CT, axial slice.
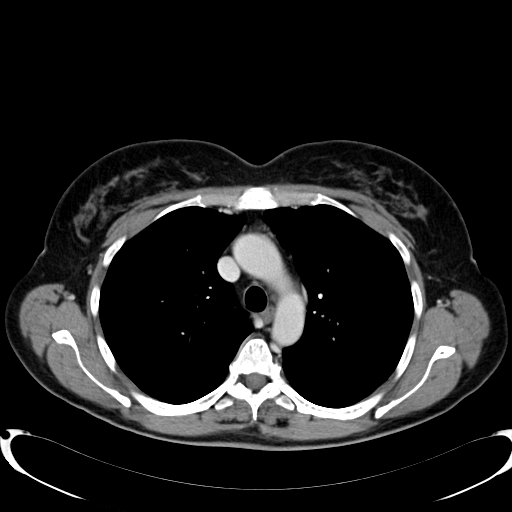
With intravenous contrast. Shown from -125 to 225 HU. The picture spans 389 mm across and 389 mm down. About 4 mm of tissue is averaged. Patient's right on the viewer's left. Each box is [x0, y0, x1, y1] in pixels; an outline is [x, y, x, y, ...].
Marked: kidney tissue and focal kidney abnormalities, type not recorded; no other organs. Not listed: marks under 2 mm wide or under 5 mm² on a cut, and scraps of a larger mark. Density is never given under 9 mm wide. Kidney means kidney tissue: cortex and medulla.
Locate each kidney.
No kidney is on this slice, which lies roughly 17 cm above the level of the kidneys.
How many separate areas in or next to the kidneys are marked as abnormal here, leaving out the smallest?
None.